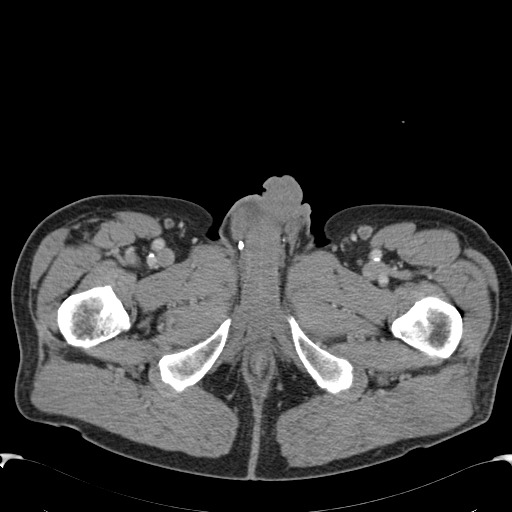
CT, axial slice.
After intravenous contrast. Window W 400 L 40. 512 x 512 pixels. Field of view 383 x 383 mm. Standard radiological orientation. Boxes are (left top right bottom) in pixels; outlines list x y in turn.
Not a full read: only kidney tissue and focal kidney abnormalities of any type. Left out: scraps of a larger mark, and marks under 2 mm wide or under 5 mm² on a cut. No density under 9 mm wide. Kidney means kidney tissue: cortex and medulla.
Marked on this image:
This slice is roughly 23 cm below the level of the kidneys and shows no kidney.